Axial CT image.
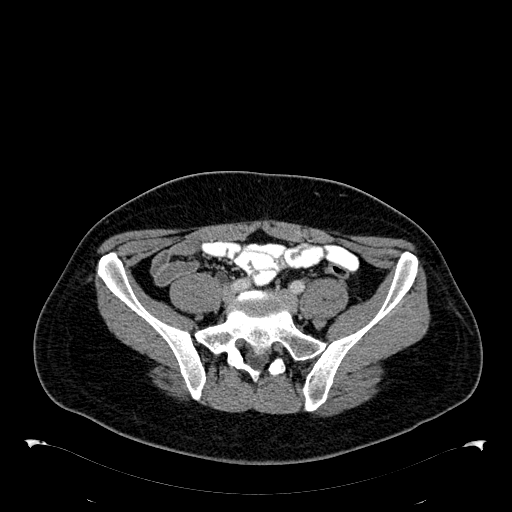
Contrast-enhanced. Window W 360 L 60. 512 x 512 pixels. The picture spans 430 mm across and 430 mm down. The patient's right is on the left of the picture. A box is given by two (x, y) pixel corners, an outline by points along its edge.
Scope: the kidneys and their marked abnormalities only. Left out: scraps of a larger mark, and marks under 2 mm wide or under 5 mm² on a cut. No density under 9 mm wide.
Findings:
The slice lies below the level of the kidneys, by about 9 cm; no kidney tissue is cut.